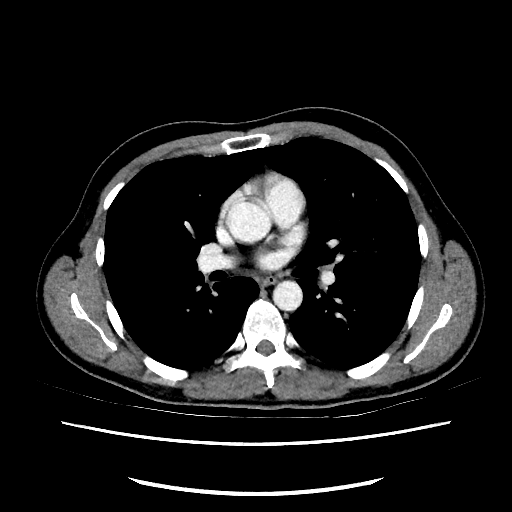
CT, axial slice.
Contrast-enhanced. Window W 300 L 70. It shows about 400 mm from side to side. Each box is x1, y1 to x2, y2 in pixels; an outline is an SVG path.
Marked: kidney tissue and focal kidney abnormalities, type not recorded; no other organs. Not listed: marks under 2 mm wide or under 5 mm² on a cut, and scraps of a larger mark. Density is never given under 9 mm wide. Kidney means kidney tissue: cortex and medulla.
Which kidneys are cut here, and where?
No kidney is on this slice, which lies about 15 cm above the level of the kidneys.
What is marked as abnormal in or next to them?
None.